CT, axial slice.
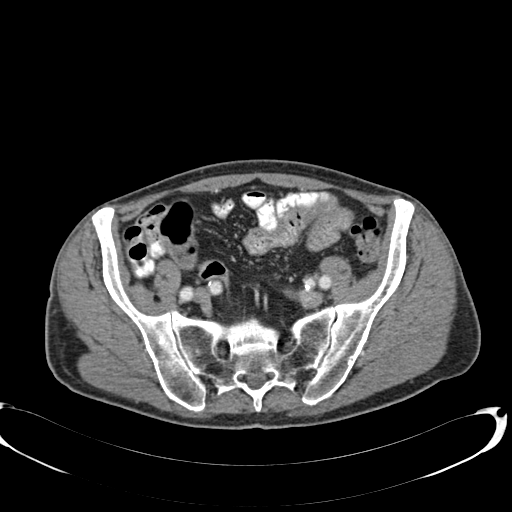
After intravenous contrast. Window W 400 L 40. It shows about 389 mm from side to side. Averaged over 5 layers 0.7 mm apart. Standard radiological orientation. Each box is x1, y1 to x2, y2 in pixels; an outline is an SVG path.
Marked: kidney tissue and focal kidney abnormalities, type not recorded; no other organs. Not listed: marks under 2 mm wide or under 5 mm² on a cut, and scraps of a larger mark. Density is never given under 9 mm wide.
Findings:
The slice lies below the level of the kidney, by about 9 cm; no kidney tissue is cut.